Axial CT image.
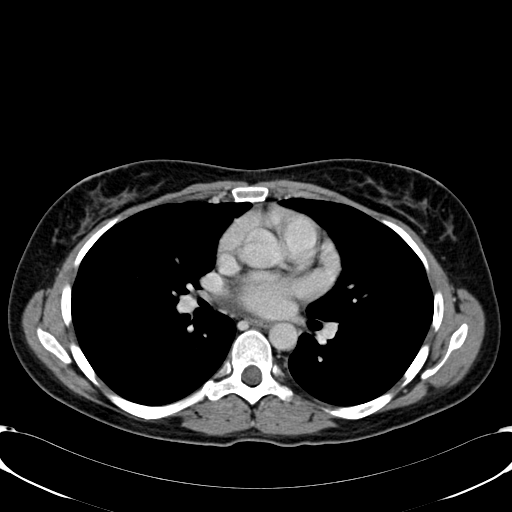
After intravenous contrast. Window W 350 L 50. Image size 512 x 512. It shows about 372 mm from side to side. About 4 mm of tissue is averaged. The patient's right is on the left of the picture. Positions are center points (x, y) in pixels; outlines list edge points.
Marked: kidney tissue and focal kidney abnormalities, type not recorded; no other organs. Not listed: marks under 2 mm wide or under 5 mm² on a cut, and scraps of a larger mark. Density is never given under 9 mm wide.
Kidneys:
The slice lies above the level of the kidneys, by roughly 10 cm; no kidney tissue is cut.